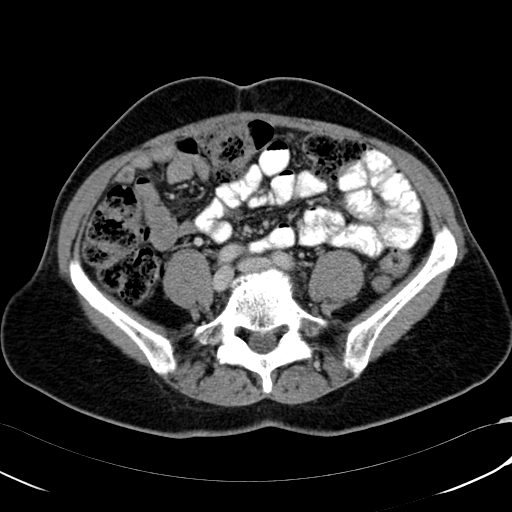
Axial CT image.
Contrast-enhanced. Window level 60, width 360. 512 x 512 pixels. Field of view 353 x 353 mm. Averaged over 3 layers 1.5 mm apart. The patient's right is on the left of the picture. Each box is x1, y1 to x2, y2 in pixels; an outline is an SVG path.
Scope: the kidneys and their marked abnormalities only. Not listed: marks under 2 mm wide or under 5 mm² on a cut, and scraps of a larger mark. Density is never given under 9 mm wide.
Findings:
The slice lies below the level of the kidneys, by about 4 cm; no kidney tissue is cut.